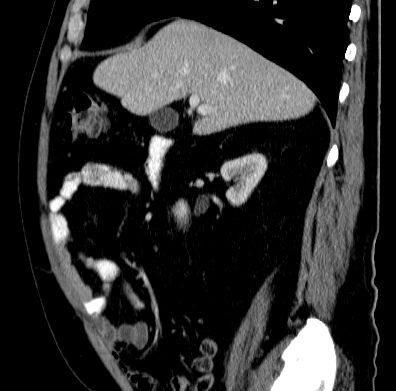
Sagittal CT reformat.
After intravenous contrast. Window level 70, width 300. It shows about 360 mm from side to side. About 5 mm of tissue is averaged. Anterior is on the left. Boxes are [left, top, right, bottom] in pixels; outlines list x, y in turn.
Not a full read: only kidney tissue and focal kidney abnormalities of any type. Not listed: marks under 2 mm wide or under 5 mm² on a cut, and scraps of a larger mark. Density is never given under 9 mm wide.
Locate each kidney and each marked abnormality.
Right kidney tissue: in two parts, outline [179, 201, 185, 201, 188, 205, 188, 215, 189, 217, 188, 222, 186, 224, 177, 224, 177, 221, 175, 219, 175, 215, 172, 211, 174, 206] and outline [253, 152, 262, 153, 266, 157, 268, 161, 266, 172, 246, 201, 240, 206, 234, 206, 231, 204, 226, 193, 229, 188, 236, 183, 236, 182, 234, 179, 231, 181, 225, 181, 220, 175, 220, 170, 224, 165, 224, 162, 233, 160].